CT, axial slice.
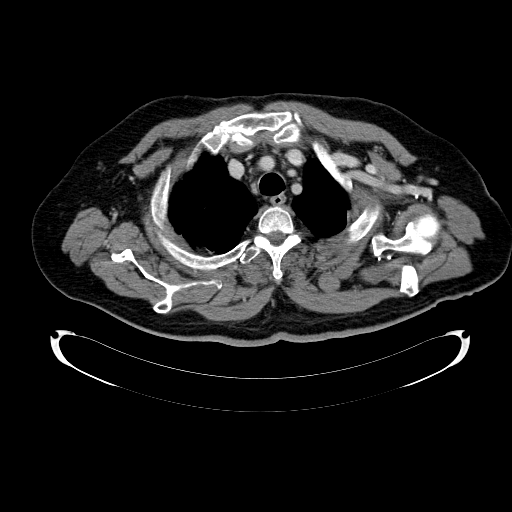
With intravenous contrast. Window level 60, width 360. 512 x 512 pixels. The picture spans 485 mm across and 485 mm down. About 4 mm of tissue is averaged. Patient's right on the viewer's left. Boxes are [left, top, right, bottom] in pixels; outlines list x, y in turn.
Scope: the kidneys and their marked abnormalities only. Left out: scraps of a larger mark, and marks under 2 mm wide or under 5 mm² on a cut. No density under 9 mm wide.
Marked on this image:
No kidney is on this slice, which lies about 24 cm above the level of the kidneys.